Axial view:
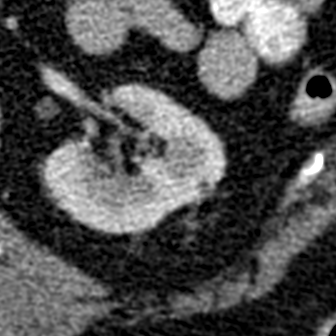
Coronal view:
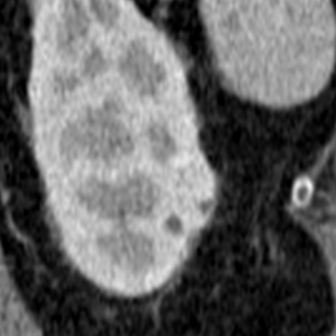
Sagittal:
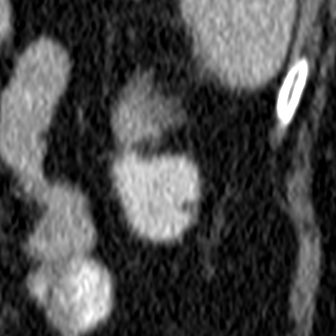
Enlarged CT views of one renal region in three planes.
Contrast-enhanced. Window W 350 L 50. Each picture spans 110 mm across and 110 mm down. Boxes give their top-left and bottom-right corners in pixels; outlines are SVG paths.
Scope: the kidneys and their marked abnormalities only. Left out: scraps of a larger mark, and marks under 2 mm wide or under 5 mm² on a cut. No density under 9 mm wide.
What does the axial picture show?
Left kidney tissue: x1=40 y1=81 x2=229 y2=239.
- Focal abnormality of the left kidney, lateral part, 6 by 6 mm, at x1=195 y1=178 x2=217 y2=202.
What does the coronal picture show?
Left kidney tissue: x1=26 y1=0 x2=220 y2=301.
- Focal abnormality of the left kidney, lateral lower pole, 8 by 6 mm, at x1=163 y1=213 x2=184 y2=239.
- 6 by 5 mm focal abnormality of the left kidney, lateral lower pole, at x1=196 y1=199 x2=216 y2=216.
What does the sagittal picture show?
The left renal parenchyma is at x1=109 y1=88 x2=204 y2=250.
Focal abnormality of the left kidney, posterior lower pole, 6 by 4 mm, at x1=179 y1=199 x2=200 y2=216.
The focal abnormality at x1=195 y1=178 x2=217 y2=202 (axial), x1=196 y1=199 x2=216 y2=216 (coronal) and x1=179 y1=199 x2=200 y2=216 (sagittal) is one and the same: left kidney, lateral lower pole, transverse 6 mm, AP 7 mm, craniocaudal 4 mm.